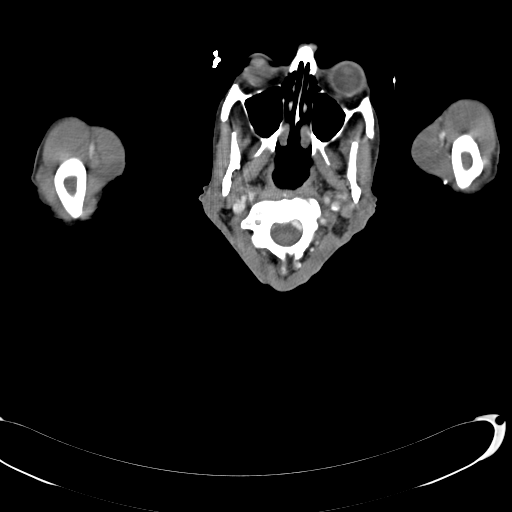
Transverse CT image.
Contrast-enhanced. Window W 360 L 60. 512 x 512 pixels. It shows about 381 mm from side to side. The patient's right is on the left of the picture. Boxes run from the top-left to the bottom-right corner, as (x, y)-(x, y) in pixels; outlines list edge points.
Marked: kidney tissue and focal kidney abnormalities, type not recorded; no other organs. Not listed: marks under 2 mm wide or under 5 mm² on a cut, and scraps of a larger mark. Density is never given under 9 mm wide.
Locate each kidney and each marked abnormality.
No kidney is on this slice, which lies roughly 42 cm above the level of the kidney.